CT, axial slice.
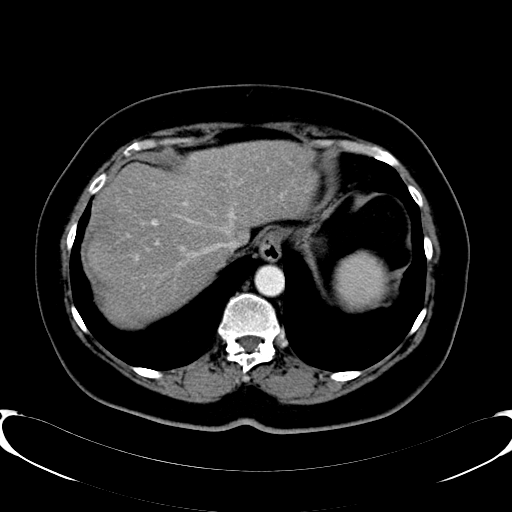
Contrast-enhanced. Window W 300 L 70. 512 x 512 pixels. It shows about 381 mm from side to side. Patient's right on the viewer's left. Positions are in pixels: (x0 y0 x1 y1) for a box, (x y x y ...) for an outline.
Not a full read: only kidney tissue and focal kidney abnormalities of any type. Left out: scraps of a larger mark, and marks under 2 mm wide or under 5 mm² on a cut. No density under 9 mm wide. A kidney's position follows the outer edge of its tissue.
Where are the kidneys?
This slice is roughly 4 cm above the level of the kidneys and shows no kidney.
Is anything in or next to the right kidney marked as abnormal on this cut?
No.
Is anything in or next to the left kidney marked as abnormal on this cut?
No.